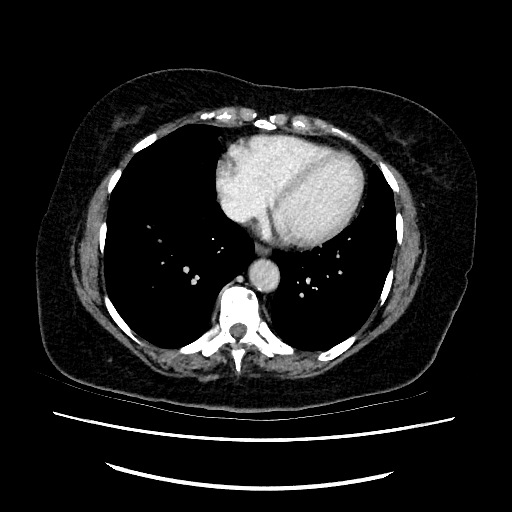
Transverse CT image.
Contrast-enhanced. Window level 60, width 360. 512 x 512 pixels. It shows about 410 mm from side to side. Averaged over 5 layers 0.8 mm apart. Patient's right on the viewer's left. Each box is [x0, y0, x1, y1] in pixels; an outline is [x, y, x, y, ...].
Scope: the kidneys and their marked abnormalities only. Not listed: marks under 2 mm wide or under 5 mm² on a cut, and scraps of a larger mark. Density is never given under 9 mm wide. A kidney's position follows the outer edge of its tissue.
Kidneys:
No kidney is on this slice, which lies about 7 cm above the level of the kidneys.